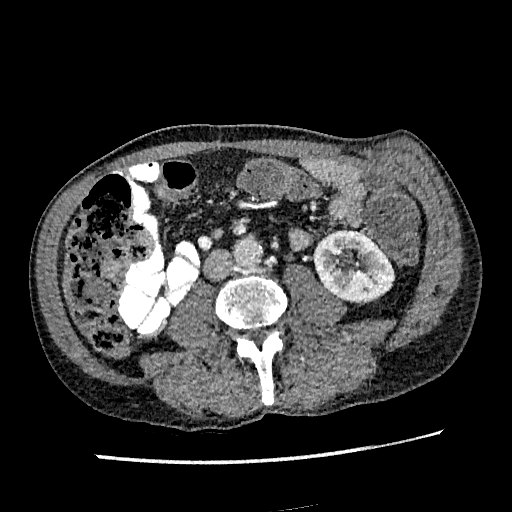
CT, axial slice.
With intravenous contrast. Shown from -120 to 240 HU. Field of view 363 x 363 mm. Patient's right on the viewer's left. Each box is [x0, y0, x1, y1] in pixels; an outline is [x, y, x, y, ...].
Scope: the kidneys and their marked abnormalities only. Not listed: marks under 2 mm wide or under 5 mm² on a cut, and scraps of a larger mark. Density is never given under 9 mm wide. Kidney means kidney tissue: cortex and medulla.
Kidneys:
The right kidney is not seen on this cut. The left renal parenchyma is at [312, 229, 397, 305].
The left kidney shows no marked focal lesion here.